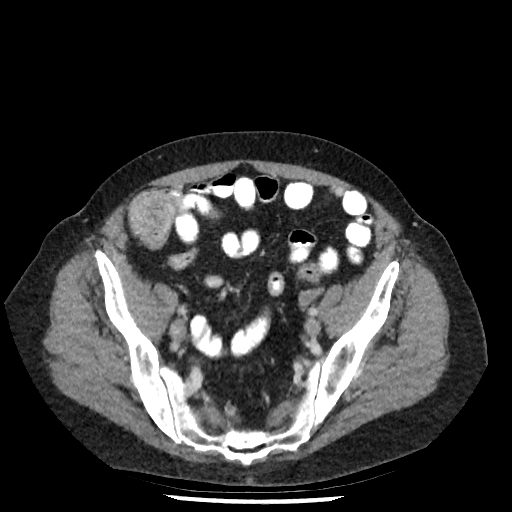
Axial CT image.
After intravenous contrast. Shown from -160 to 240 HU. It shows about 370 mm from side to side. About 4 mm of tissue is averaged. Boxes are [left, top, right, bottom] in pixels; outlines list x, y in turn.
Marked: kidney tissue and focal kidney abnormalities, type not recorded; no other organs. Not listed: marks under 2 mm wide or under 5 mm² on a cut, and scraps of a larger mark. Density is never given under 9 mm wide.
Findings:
This slice is about 8 cm below the level of the kidneys and shows no kidney.